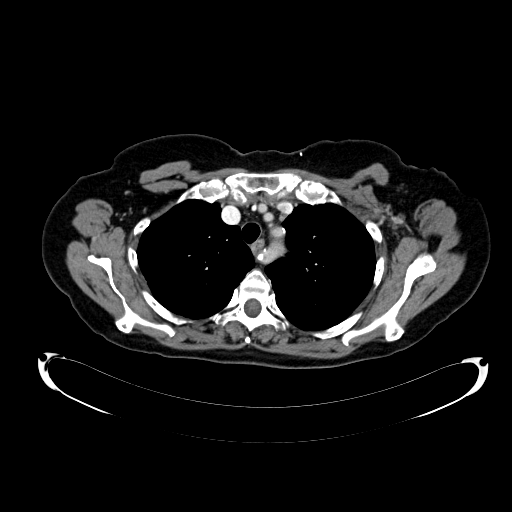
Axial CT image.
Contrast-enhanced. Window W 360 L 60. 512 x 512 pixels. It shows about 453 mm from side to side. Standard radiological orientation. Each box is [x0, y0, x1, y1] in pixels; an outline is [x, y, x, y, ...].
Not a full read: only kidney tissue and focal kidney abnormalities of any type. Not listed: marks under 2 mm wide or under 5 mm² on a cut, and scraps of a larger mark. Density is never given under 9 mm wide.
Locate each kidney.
The slice lies above the level of the kidneys, by roughly 22 cm; no kidney tissue is cut.
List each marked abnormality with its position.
None.